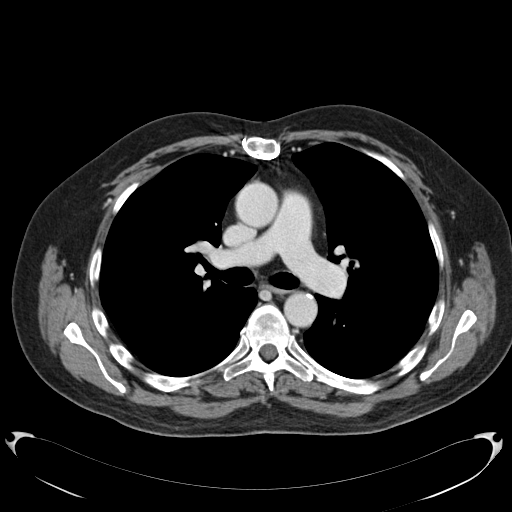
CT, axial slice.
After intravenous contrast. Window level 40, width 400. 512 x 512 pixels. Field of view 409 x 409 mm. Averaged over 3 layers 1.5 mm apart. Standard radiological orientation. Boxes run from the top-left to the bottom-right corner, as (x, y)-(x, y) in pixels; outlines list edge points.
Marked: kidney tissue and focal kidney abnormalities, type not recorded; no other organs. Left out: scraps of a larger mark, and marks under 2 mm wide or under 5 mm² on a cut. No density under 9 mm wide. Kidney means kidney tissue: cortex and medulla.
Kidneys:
No kidney is on this slice, which lies roughly 14 cm above the level of the kidneys.